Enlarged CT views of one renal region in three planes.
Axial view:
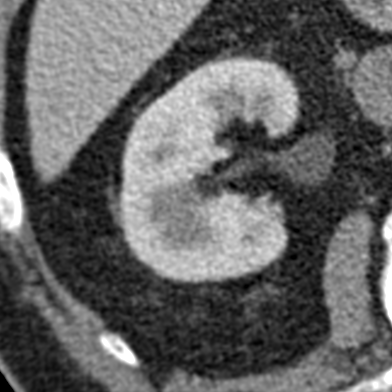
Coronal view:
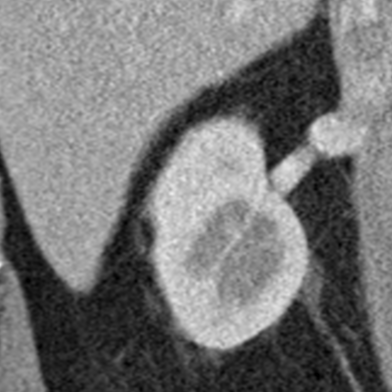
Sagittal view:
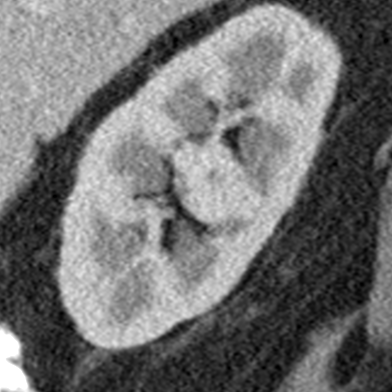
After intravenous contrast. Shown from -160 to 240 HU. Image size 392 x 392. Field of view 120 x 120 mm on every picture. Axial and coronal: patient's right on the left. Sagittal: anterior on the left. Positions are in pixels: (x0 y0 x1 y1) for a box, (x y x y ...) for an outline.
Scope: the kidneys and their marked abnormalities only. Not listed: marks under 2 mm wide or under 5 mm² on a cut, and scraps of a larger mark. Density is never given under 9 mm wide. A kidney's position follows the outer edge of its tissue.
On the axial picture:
The right renal parenchyma is at (114 57 303 287).
No focal abnormality is marked in the right kidney on this image.
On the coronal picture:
Right kidney (145 115 313 353).
No focal lesion is recorded in the right kidney on this cut.
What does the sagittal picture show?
Right kidney (54 0 344 352).
No focal lesion is recorded in the right kidney on this cut.